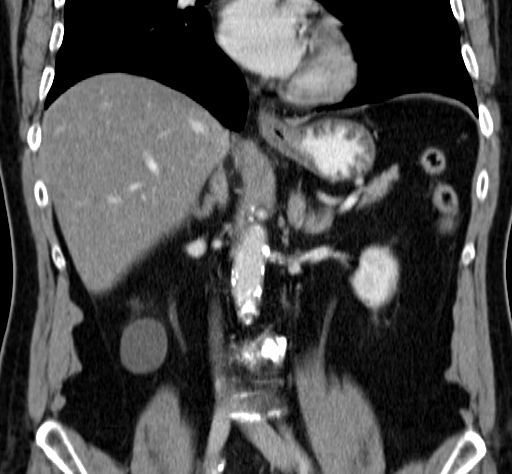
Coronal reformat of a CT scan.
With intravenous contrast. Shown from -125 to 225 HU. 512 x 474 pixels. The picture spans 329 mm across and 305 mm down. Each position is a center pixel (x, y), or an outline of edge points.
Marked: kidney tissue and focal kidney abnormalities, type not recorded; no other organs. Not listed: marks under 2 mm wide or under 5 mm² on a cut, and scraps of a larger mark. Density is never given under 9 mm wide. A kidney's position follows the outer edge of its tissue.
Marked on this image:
No right kidney tissue is outlined on this cut, only the focal abnormality. Left kidney tissue: outline (376, 248) (390, 254) (394, 258) (398, 266) (398, 277) (393, 284) (389, 300) (382, 305) (372, 306) (367, 300) (363, 300) (357, 292) (354, 286) (353, 276) (356, 273) (365, 255) (365, 251).
| Finding and side | Description | Size on this cut | Attenuation | Position |
|---|---|---|---|---|
| focal abnormality, right kidney | - | 36 x 31 mm | attenuation near 10 HU, close to water in density | center (143, 345) |